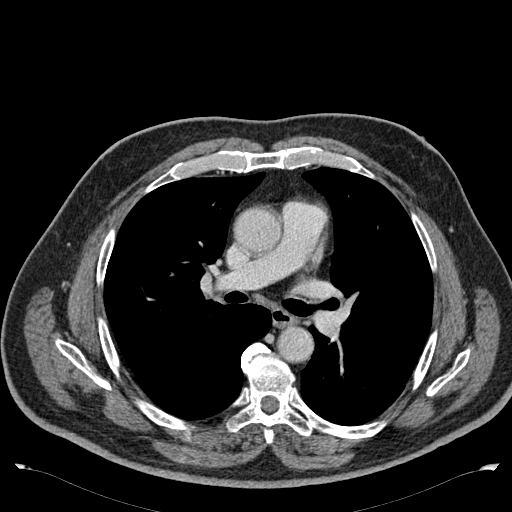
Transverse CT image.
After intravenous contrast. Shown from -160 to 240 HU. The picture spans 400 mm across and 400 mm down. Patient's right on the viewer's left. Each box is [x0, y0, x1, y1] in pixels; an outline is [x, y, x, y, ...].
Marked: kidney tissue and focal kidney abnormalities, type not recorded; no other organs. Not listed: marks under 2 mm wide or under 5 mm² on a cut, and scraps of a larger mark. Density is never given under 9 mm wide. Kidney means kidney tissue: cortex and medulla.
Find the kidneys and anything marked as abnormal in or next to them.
No kidney is on this slice, which lies roughly 15 cm above the level of the kidneys.